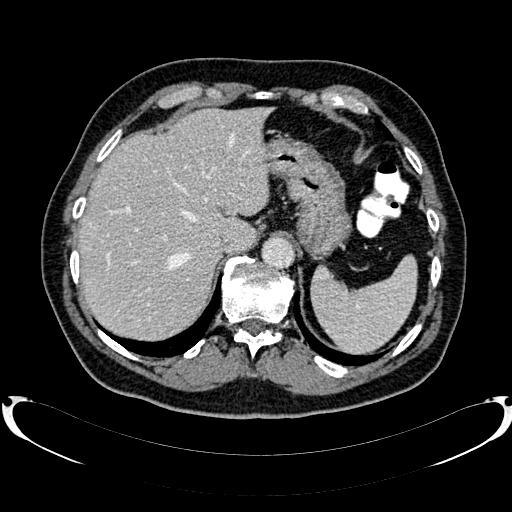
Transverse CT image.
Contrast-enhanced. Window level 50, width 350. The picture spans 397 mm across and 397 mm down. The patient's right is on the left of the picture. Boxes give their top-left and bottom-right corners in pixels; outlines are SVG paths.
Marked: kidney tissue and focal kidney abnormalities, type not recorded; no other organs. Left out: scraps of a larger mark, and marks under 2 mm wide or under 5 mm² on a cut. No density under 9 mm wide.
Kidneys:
The slice lies above the level of the kidneys, by roughly 4 cm; no kidney tissue is cut.